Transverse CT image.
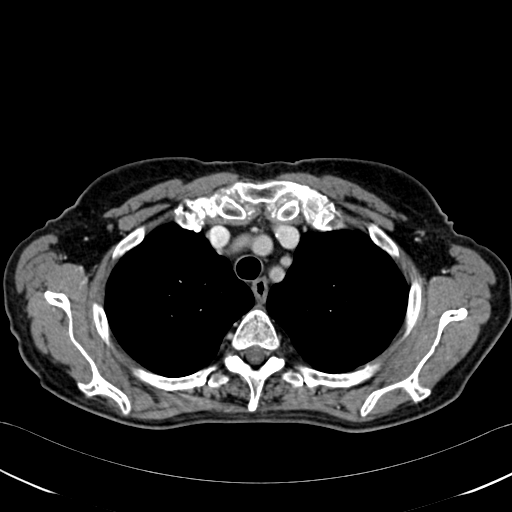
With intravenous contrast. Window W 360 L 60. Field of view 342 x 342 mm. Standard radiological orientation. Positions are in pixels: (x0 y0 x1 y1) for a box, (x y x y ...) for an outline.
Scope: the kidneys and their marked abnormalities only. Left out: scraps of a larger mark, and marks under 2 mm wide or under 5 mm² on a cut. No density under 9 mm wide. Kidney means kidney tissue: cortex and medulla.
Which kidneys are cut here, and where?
The slice lies above the level of the kidneys, by about 22 cm; no kidney tissue is cut.
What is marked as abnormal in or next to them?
None.